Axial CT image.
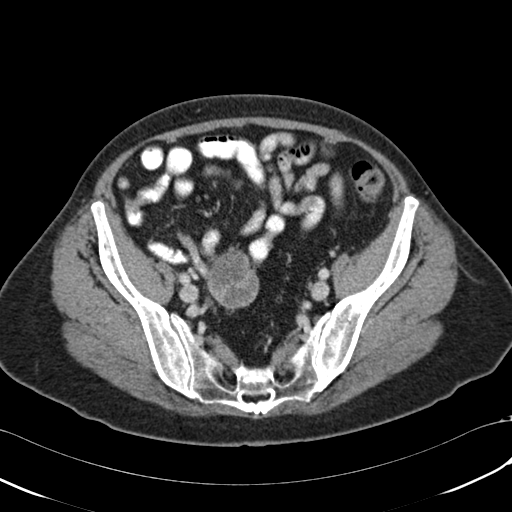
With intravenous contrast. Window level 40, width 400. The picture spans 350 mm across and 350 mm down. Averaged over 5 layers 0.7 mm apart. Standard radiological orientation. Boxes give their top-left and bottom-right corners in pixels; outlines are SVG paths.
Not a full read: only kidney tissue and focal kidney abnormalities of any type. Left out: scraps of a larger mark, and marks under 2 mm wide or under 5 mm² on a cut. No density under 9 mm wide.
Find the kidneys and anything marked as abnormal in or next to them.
This slice is roughly 9 cm below the level of the kidneys and shows no kidney.